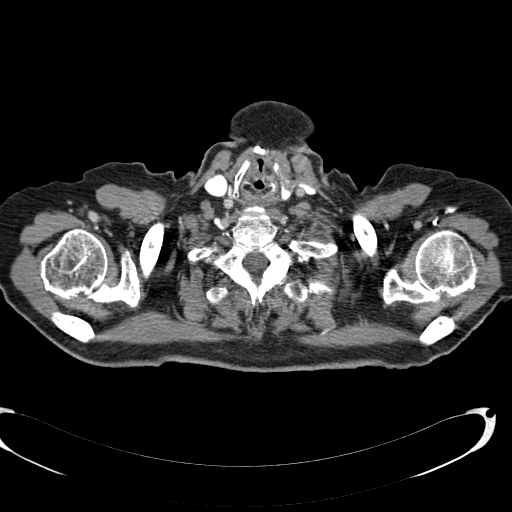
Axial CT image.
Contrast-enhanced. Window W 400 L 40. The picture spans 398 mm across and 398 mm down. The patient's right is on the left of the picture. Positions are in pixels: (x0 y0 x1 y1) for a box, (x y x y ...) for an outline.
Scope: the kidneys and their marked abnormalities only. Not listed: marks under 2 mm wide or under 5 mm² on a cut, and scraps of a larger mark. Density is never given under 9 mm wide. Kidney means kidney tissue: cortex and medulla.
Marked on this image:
The slice lies above the level of the kidneys, by roughly 26 cm; no kidney tissue is cut.